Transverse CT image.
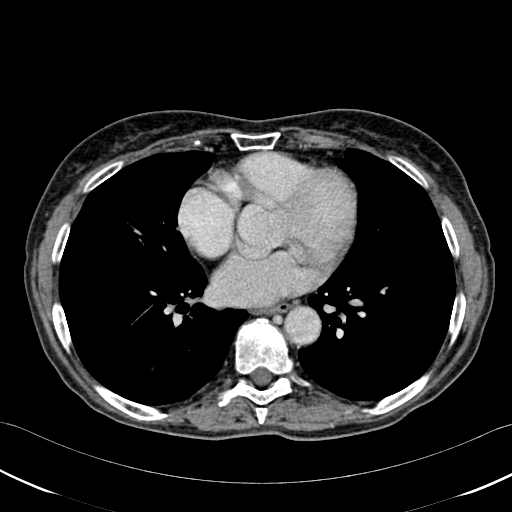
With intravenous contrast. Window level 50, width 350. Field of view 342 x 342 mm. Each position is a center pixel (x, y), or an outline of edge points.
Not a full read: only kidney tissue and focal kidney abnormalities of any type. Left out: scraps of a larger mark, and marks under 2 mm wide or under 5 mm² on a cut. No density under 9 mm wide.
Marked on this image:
No kidney is on this slice, which lies roughly 11 cm above the level of the kidneys.